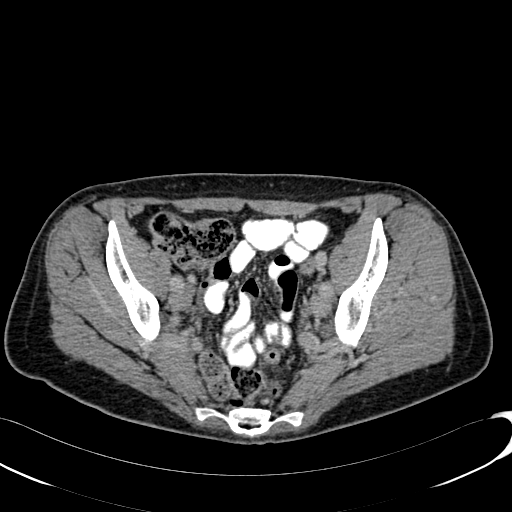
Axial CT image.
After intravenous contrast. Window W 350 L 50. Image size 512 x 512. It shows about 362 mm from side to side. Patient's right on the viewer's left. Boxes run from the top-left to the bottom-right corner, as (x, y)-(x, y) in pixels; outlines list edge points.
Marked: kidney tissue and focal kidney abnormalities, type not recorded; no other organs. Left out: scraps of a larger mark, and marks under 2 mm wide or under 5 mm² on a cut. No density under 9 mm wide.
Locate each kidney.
No kidney is on this slice, which lies about 13 cm below the level of the kidneys.
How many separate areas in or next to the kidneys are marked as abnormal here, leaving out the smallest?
None.